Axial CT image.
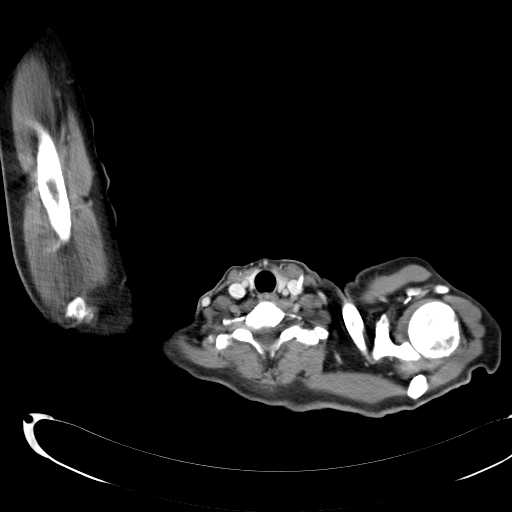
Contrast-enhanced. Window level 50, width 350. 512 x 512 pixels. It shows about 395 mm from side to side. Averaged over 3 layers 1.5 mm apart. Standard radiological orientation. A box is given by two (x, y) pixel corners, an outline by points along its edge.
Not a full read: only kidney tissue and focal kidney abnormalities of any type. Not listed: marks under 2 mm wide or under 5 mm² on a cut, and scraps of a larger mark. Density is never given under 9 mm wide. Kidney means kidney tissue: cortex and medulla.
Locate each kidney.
No kidney is on this slice, which lies roughly 23 cm above the level of the kidneys.
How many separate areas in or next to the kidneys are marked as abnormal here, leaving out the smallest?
None.